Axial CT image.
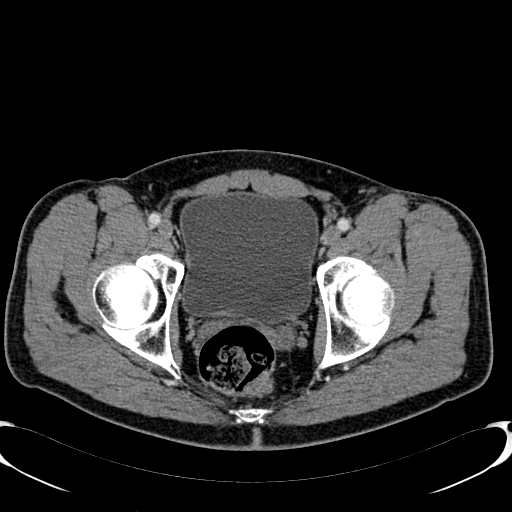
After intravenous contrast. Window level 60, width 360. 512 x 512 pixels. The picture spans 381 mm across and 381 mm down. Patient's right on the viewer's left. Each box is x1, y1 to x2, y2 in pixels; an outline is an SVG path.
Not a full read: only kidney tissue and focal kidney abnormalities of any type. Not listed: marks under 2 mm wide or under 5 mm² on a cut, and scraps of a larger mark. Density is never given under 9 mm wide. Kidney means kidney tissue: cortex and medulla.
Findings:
This slice is roughly 19 cm below the level of the kidneys and shows no kidney.